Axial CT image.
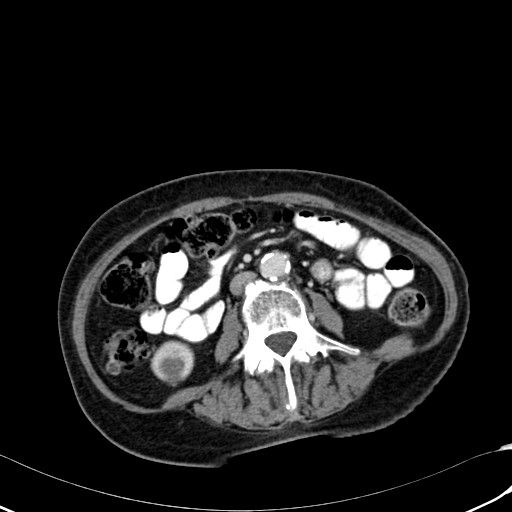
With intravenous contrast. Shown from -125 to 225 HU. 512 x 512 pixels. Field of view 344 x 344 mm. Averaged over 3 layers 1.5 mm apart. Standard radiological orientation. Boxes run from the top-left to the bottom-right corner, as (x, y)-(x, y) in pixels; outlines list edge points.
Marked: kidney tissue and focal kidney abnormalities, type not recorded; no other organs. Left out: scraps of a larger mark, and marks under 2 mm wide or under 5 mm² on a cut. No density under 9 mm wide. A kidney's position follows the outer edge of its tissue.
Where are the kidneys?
Right kidney tissue: outline (170, 343) (184, 345) (192, 351) (193, 363) (189, 373) (183, 380) (179, 377) (180, 370) (184, 365) (183, 362) (179, 358) (178, 359) (168, 358) (163, 362) (161, 366) (161, 369) (164, 373) (168, 375) (167, 379) (160, 378) (153, 371) (153, 361) (155, 356) (161, 348), cut through its lower third. No left kidney on this image.
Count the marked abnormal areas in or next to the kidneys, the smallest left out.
One.
1.6 x 1.4 cm focal lesion of the right kidney, at (160, 357)-(185, 382); about 30 HU inside, lower than the kidney tissue beside it (about 125 HU).